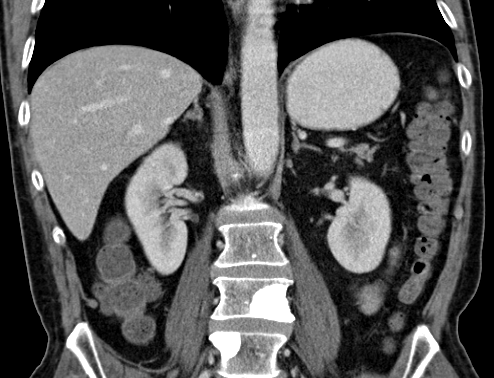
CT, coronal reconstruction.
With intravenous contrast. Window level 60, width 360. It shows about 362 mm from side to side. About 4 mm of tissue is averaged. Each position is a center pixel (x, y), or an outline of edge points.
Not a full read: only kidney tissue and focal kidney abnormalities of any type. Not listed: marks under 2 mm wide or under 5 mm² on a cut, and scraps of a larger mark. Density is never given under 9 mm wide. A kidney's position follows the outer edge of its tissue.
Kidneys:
Right kidney tissue: outline (164, 144) (173, 144) (182, 151) (188, 169) (187, 177) (182, 184) (174, 186) (168, 195) (171, 198) (171, 201) (168, 203) (161, 203) (159, 205) (160, 208) (166, 214) (166, 220) (168, 221) (171, 216) (180, 217) (186, 224) (188, 233) (187, 246) (181, 264) (175, 272) (169, 275) (161, 274) (151, 265) (137, 236) (135, 229) (131, 224) (125, 206) (125, 194) (134, 175) (141, 167) (146, 158) (153, 151). Left kidney tissue: outline (355, 176) (361, 176) (371, 181) (381, 189) (387, 198) (390, 216) (392, 220) (389, 240) (379, 265) (375, 269) (365, 273) (353, 273) (344, 268) (333, 255) (326, 237) (328, 234) (329, 226) (333, 221) (338, 208) (342, 203) (345, 203) (349, 199) (350, 188) (348, 181) (351, 177).
No focal abnormality is marked in either kidney on this image.